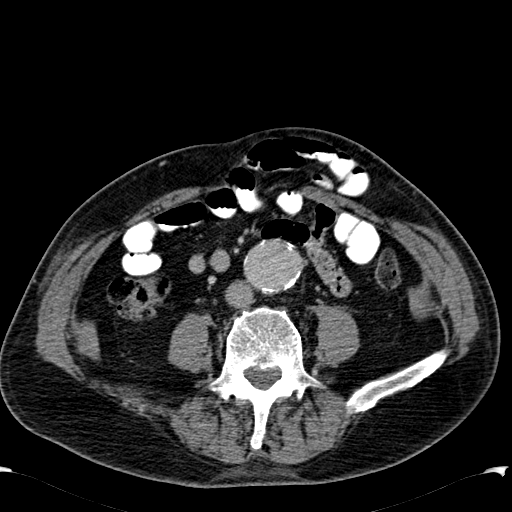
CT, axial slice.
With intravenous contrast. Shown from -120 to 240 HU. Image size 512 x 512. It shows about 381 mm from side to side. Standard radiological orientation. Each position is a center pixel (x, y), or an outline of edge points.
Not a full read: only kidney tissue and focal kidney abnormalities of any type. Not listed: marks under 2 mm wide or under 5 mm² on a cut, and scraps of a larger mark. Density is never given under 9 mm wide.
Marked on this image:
No kidney is on this slice, which lies less than 3 cm below the level of the kidneys.